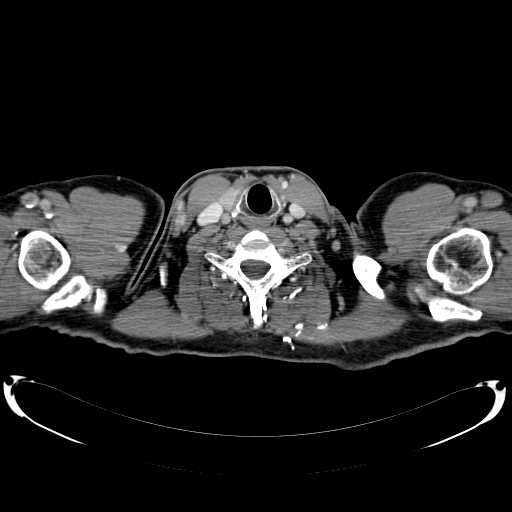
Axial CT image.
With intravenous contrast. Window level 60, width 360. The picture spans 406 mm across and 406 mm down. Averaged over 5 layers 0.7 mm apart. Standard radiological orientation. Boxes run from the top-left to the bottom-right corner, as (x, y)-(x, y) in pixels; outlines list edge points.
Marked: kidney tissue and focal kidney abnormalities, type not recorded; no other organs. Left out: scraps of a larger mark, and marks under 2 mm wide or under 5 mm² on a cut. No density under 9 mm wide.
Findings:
No kidney is on this slice, which lies about 32 cm above the level of the kidneys.